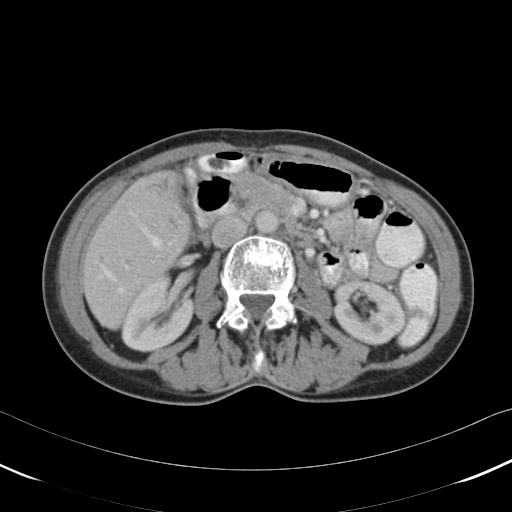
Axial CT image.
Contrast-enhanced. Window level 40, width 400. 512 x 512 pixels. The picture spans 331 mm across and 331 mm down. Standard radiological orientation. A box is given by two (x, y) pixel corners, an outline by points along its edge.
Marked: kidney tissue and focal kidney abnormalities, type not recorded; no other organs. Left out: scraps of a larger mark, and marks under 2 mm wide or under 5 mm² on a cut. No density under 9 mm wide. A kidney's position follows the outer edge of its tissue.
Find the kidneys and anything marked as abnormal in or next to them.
Right kidney tissue: (120, 273)-(195, 352). The left renal parenchyma is at (332, 278)-(406, 347).
No lesion is recorded in the left kidney on this cut.